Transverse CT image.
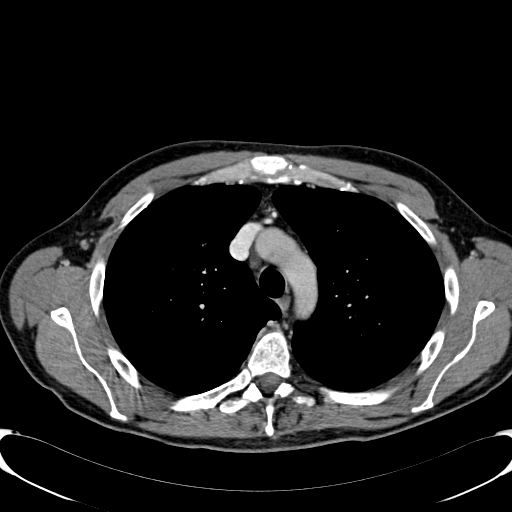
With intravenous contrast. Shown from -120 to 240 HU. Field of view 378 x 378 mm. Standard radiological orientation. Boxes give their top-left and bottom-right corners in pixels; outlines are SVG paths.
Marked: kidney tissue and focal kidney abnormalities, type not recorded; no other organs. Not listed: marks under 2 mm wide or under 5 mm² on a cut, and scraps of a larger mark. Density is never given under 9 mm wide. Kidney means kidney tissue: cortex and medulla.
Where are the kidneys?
This slice is about 22 cm above the level of the kidney and shows no kidney.
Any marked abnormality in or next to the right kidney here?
No.
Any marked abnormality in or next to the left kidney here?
No.